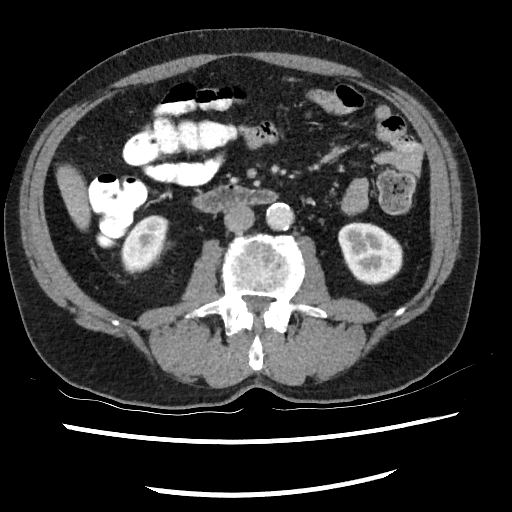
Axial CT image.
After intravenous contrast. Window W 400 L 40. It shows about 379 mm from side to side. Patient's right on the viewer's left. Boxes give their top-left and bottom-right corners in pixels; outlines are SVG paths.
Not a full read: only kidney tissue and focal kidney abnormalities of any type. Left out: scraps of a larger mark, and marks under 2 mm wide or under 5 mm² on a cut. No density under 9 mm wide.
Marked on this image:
The right renal parenchyma is at x1=121 y1=214 x2=170 y2=274. Left kidney tissue: x1=337 y1=221 x2=405 y2=286, cut through its lower third.
No focal abnormality is marked in either kidney on this image.